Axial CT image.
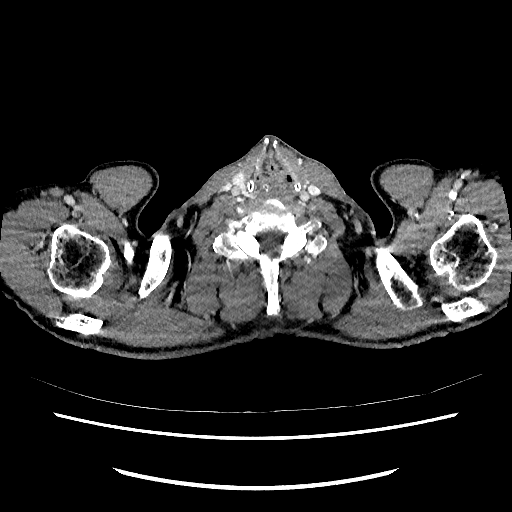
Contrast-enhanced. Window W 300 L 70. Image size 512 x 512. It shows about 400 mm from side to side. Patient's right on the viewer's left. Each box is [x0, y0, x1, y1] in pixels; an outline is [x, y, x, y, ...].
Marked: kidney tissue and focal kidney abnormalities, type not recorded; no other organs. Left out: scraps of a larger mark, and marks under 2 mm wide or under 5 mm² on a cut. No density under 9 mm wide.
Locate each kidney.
No kidney is on this slice, which lies about 29 cm above the level of the kidneys.
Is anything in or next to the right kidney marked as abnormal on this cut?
No.
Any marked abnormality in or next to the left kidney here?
No.